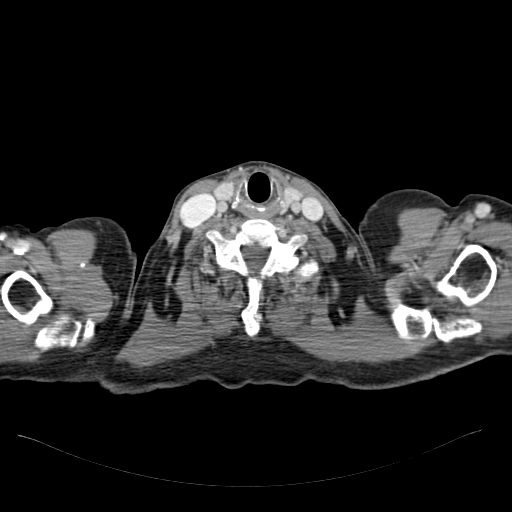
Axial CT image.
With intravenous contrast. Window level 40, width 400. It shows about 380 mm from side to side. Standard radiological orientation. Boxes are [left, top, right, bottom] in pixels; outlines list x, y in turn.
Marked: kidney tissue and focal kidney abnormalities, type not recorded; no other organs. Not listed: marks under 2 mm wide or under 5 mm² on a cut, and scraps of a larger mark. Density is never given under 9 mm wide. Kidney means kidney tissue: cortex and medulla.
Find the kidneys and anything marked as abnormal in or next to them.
No kidney is on this slice, which lies roughly 29 cm above the level of the kidneys.